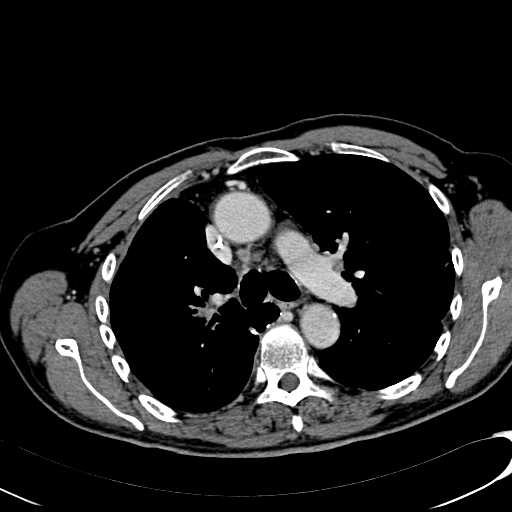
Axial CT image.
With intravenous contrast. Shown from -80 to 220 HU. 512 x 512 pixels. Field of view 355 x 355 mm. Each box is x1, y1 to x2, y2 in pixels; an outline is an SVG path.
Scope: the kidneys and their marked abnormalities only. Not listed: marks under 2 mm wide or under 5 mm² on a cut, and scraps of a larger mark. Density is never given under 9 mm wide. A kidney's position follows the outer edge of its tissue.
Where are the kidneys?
This slice is about 16 cm above the level of the kidneys and shows no kidney.
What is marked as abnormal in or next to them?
None.